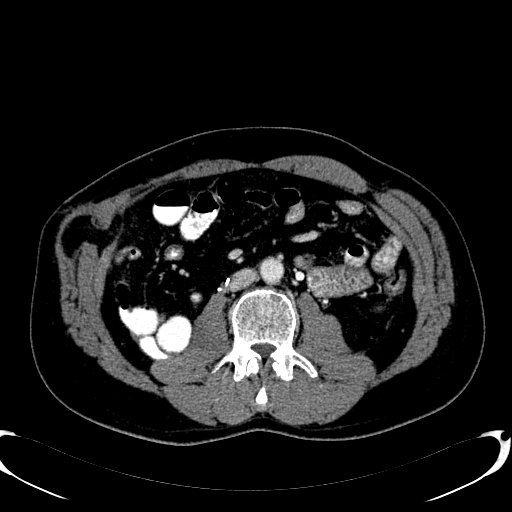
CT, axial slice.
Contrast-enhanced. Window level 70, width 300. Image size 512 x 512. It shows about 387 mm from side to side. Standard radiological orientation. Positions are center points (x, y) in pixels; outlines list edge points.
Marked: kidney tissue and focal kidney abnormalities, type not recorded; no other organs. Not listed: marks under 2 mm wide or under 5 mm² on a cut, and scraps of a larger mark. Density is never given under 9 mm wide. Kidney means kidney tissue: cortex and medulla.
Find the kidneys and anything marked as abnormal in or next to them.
No kidney is on this slice, which lies less than 3 cm below the level of the kidney.